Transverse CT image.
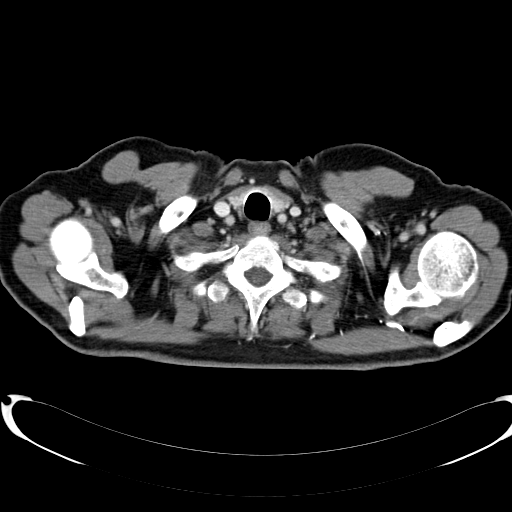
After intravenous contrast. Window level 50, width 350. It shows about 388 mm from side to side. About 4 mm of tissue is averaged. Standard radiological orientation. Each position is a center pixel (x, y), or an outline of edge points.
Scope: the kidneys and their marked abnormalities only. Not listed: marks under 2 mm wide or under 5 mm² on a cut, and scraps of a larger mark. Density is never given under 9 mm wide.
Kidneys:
No kidney is on this slice, which lies about 29 cm above the level of the kidneys.